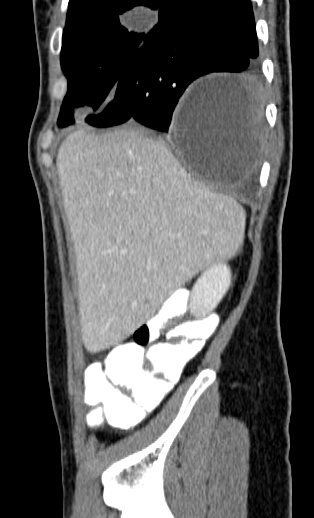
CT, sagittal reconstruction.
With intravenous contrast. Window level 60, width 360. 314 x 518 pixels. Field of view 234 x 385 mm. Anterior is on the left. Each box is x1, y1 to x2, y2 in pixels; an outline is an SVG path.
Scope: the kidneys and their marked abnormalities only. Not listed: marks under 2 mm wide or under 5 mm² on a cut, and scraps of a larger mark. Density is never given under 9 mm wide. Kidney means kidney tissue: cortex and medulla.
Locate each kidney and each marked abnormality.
Right kidney x1=188 y1=264 x2=231 y2=318.
No lesion is recorded in the right kidney on this cut.